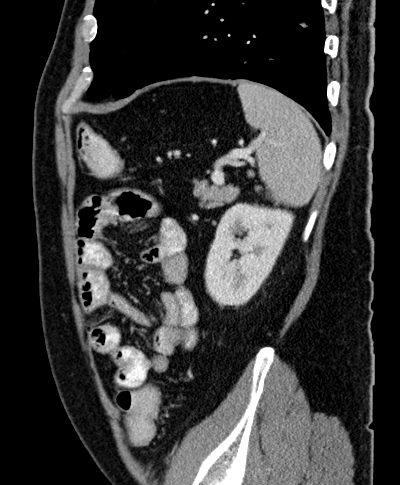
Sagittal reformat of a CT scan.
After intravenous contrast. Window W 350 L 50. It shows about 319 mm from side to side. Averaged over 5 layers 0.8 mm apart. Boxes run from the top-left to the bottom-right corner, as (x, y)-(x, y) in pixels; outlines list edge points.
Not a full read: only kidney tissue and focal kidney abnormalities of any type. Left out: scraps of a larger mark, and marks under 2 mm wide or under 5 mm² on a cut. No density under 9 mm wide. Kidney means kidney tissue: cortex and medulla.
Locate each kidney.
The left renal parenchyma is at (203, 202)-(294, 308).
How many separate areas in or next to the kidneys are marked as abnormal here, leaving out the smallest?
None.
No focal abnormality is marked in the left kidney on this image.